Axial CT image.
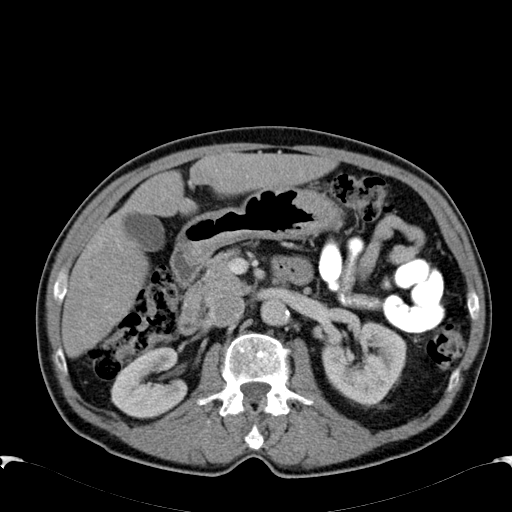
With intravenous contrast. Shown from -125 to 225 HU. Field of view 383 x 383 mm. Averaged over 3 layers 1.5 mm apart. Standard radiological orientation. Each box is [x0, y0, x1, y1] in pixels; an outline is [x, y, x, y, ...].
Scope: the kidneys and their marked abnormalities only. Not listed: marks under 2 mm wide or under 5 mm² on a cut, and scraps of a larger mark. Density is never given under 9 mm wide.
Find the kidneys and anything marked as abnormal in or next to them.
The right renal parenchyma is at [110, 346, 189, 420], at the level of its interpolar region. Left kidney tissue: [320, 320, 408, 406], cut through its interpolar region.
No lesion is recorded in either kidney on this cut.